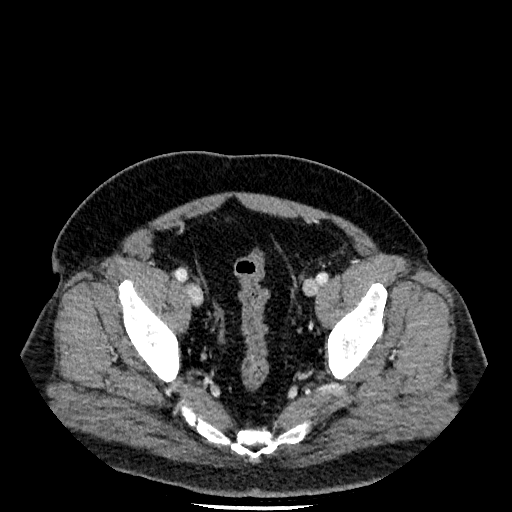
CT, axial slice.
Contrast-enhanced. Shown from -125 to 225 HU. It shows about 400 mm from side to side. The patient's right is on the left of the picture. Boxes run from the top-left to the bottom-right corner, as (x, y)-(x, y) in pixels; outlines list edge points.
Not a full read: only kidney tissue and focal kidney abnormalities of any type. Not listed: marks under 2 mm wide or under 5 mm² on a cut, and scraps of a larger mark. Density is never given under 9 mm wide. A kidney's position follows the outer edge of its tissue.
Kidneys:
The slice lies below the level of the kidney, by roughly 12 cm; no kidney tissue is cut.